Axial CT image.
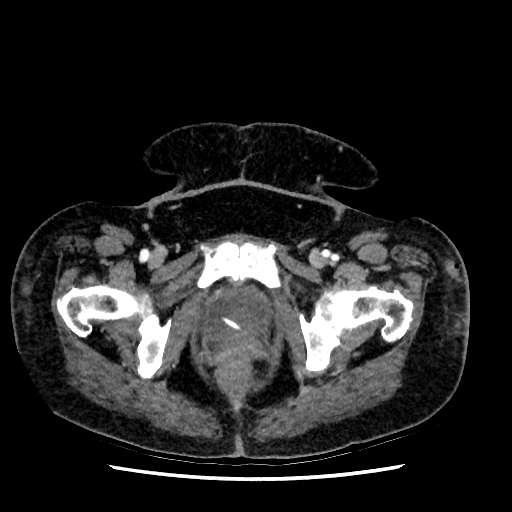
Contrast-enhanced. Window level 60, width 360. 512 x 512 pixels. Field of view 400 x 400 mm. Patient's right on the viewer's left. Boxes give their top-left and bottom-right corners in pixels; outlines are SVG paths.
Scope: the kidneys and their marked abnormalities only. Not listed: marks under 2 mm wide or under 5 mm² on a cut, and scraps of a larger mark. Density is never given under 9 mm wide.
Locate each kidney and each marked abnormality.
This slice is roughly 16 cm below the level of the kidneys and shows no kidney.